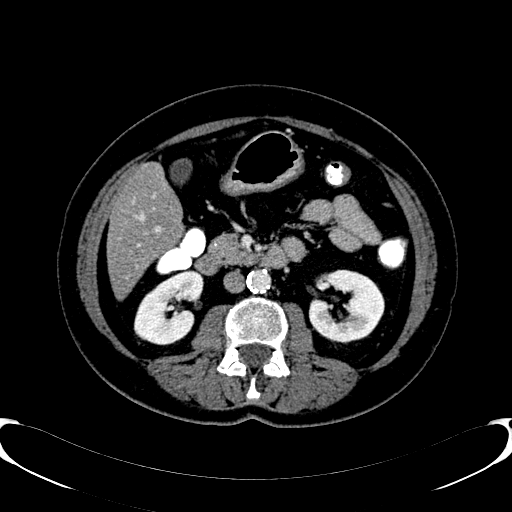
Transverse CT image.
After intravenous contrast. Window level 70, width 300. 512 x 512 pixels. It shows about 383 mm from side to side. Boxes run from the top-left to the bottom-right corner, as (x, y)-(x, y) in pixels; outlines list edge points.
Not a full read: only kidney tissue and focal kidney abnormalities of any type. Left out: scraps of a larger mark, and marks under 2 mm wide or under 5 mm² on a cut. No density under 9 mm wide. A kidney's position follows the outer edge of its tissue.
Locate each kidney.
Right kidney tissue: outline (181, 272) (198, 272) (203, 279) (203, 289) (201, 296) (195, 299) (194, 297) (174, 297) (168, 303) (168, 308) (164, 312) (164, 316) (169, 320) (175, 315) (179, 314) (183, 310) (188, 310) (193, 313) (194, 323) (191, 330) (184, 338) (165, 346) (151, 344) (142, 339) (135, 332) (134, 325) (138, 308) (142, 299) (157, 285) (169, 280), cut through its interpolar region. Left kidney tissue: outline (334, 270) (349, 270) (361, 274) (373, 281) (383, 294) (384, 313) (374, 330) (362, 339) (341, 343) (330, 340) (317, 332) (309, 321) (309, 310) (314, 300) (326, 302) (331, 316) (336, 320) (340, 321) (346, 317) (347, 307) (353, 296) (349, 293) (335, 289) (331, 285) (329, 285) (325, 280) (324, 281) (324, 278) (323, 281) (319, 282) (323, 275), cut through its interpolar region.
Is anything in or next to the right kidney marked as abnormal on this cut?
No. The right kidney shows no marked lesion here.
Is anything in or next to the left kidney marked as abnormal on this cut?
No. The left kidney shows no marked lesion here.